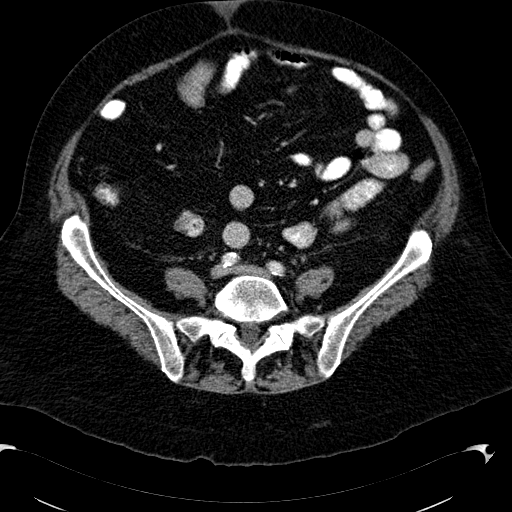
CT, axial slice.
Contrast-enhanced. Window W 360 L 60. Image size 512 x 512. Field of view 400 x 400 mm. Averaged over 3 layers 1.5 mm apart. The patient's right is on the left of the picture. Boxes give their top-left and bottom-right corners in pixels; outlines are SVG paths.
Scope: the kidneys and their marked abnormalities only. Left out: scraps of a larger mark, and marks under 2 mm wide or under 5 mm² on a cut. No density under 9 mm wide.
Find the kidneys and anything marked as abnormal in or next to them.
No kidney is on this slice, which lies about 5 cm below the level of the kidneys.